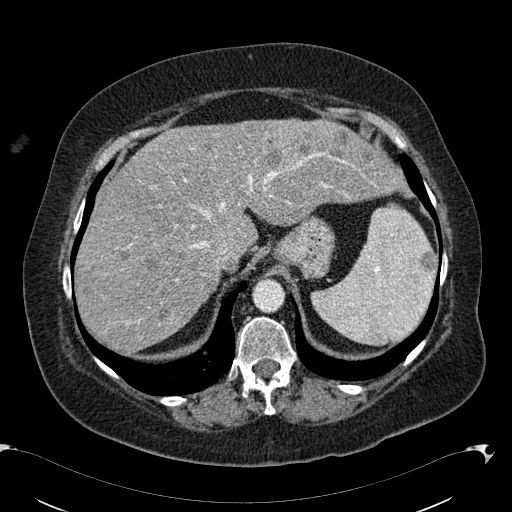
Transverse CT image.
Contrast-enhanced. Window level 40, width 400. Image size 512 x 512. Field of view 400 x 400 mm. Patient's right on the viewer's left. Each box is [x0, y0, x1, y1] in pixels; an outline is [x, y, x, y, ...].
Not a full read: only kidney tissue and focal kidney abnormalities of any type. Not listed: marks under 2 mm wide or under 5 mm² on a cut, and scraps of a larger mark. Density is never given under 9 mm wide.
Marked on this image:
The slice lies above the level of the kidneys, by less than 3 cm; no kidney tissue is cut.